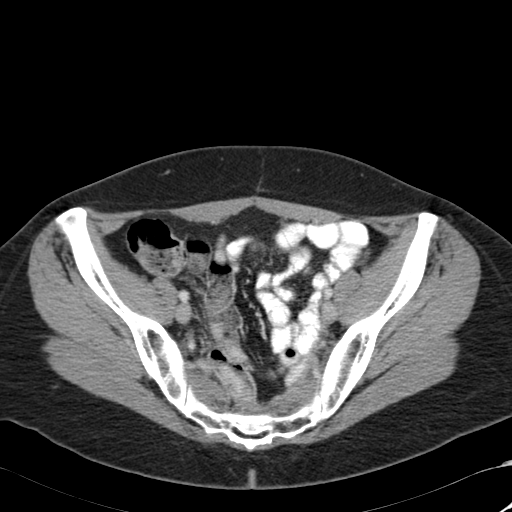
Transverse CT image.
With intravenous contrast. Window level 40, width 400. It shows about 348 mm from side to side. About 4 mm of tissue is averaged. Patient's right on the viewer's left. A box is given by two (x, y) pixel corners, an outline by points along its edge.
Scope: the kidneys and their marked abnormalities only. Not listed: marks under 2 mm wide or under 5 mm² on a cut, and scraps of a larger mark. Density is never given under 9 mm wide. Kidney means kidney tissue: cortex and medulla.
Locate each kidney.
The slice lies below the level of the kidneys, by roughly 7 cm; no kidney tissue is cut.
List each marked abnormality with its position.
None.